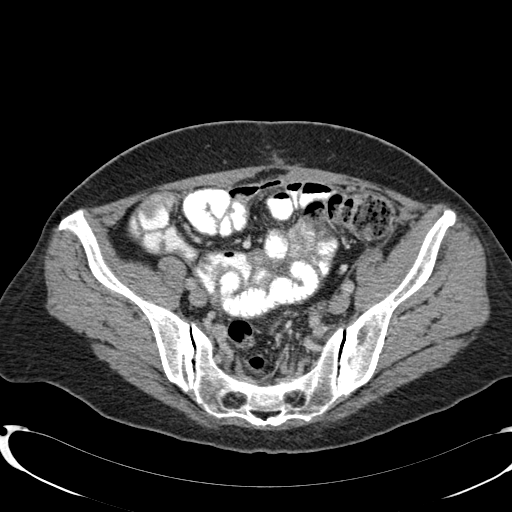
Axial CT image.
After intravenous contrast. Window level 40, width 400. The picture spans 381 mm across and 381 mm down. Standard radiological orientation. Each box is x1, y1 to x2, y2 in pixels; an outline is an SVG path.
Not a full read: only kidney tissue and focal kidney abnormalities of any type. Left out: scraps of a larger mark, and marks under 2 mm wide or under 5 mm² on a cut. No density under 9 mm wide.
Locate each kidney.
This slice is about 8 cm below the level of the kidneys and shows no kidney.
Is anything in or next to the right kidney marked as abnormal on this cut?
No.
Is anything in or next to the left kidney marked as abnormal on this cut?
No.